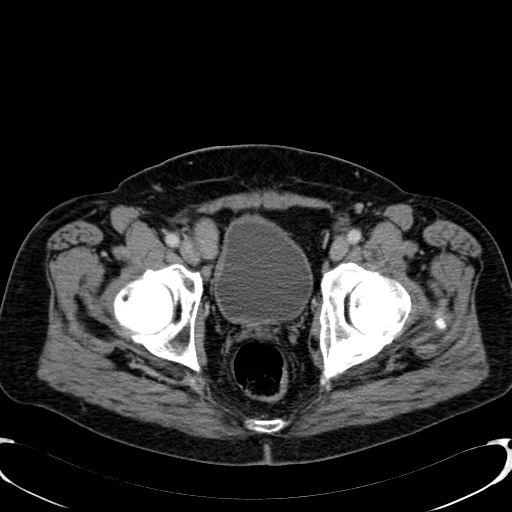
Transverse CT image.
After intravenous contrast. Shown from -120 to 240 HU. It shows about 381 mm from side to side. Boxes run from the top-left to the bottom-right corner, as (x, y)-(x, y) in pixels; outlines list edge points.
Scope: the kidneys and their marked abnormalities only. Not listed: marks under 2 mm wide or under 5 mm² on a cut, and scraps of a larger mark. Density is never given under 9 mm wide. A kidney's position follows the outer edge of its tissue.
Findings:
The slice lies below the level of the kidneys, by about 17 cm; no kidney tissue is cut.